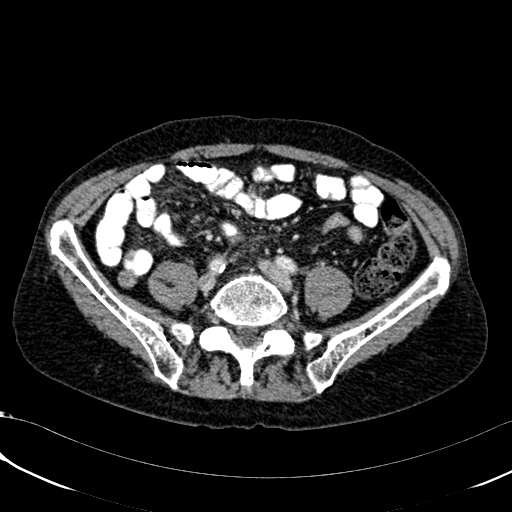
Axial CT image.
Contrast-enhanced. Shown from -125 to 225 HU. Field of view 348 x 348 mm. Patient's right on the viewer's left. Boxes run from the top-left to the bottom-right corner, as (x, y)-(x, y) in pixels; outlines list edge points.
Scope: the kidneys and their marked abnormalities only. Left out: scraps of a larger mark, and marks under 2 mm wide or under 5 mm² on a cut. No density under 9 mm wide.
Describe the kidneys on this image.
The slice lies below the level of the kidneys, by roughly 4 cm; no kidney tissue is cut.